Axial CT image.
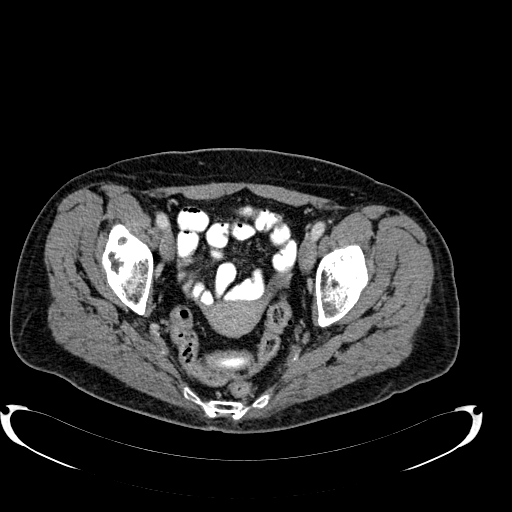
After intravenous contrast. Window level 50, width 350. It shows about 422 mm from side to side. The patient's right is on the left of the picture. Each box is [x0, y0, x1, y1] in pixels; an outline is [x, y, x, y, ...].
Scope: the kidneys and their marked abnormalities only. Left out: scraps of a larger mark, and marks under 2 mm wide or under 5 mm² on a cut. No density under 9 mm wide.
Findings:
The slice lies below the level of the kidneys, by about 15 cm; no kidney tissue is cut.